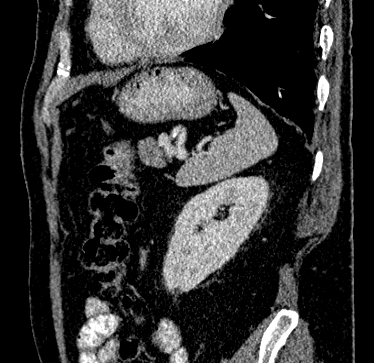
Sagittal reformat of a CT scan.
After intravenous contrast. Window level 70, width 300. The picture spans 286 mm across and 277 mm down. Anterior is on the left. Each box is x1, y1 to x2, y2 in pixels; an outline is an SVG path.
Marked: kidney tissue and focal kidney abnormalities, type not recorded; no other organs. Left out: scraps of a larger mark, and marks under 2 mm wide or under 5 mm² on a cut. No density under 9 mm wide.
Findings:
Left kidney tissue: x1=161 y1=174 x2=271 y2=295.
[{"finding": "lesion", "kidney": "left", "site": "lower pole", "size": "6 x 5 mm", "location": "x1=173 y1=287 x2=182 y2=295"}]